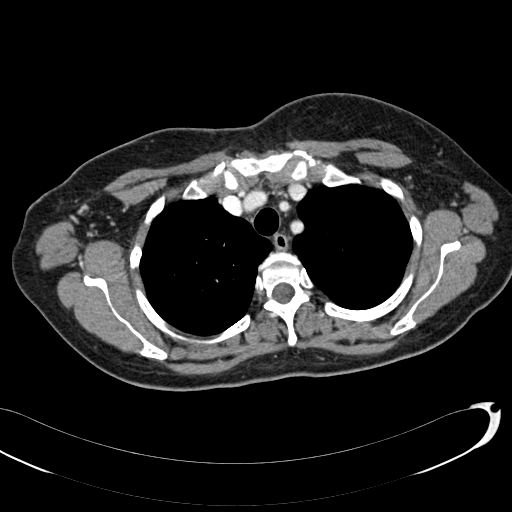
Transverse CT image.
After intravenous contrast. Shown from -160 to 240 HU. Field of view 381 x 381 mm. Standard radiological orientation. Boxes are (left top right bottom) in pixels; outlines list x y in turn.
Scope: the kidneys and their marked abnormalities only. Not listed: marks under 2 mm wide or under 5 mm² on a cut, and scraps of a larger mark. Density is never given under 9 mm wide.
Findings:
No kidney is on this slice, which lies roughly 23 cm above the level of the kidneys.